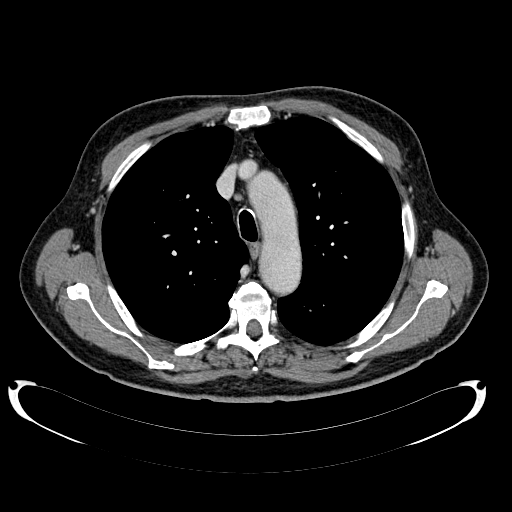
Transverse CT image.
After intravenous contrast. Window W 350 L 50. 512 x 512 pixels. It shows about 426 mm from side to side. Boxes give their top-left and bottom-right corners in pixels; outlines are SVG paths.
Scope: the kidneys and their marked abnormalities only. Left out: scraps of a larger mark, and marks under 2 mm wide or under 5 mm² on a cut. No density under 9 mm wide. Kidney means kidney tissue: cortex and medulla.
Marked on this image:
This slice is about 19 cm above the level of the kidneys and shows no kidney.